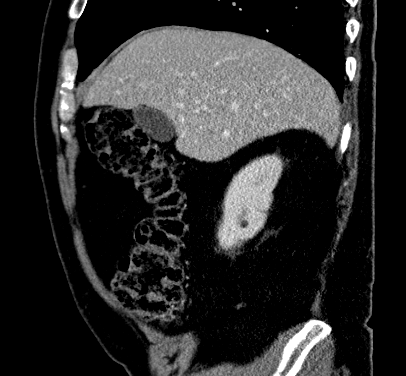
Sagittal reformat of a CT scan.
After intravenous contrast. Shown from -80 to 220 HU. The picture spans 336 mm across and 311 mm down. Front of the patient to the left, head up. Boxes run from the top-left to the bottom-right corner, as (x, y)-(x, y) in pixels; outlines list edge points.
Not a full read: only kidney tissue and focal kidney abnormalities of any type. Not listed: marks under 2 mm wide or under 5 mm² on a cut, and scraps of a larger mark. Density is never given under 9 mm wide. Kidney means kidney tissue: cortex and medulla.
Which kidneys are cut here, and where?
The right renal parenchyma is at (217, 153)-(284, 248).
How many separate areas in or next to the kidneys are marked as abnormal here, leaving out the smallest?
One.
- 7 x 7 mm focal abnormality of the right kidney, at (239, 219)-(249, 229).